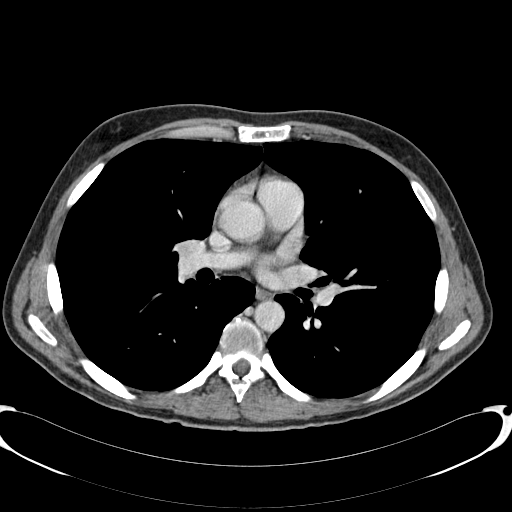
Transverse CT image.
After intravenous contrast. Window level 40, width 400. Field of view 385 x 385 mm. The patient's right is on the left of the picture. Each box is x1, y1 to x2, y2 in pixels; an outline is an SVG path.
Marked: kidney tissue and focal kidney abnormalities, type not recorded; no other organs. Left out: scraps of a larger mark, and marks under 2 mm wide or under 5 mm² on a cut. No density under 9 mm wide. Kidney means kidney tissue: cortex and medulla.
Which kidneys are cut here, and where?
This slice is about 16 cm above the level of the kidneys and shows no kidney.
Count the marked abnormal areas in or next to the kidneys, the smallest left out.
None.